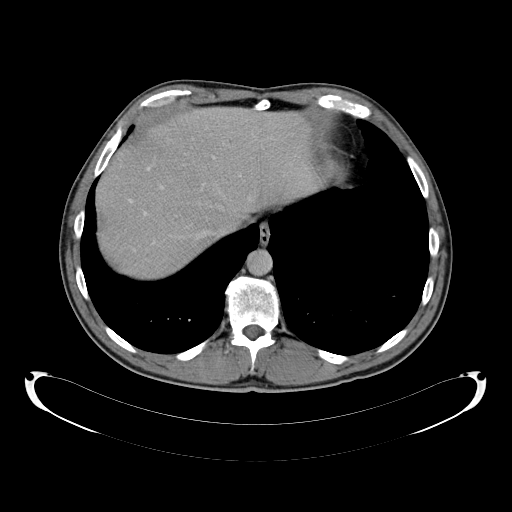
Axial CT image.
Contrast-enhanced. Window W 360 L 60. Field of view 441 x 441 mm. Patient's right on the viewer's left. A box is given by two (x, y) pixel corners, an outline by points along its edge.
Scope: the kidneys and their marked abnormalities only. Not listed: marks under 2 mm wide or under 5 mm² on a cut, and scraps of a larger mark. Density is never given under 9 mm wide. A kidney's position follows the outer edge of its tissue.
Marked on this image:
No kidney is on this slice, which lies about 5 cm above the level of the kidneys.